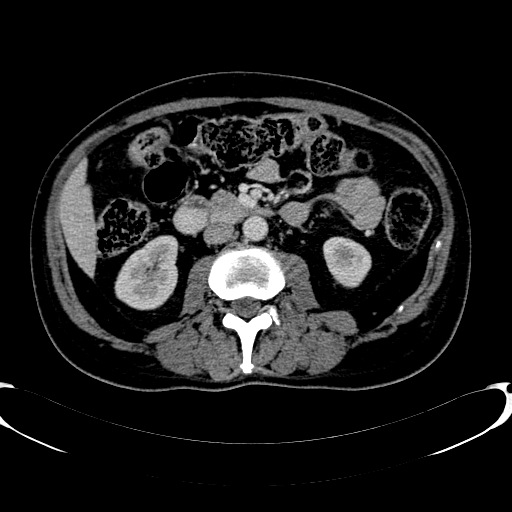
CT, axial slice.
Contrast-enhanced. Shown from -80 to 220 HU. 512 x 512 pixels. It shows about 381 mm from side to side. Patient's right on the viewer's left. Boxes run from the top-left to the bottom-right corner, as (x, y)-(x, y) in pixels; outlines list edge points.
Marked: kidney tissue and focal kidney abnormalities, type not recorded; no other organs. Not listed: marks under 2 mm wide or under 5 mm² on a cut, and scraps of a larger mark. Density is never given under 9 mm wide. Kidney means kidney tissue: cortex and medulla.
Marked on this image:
Right kidney tissue: (114, 233)-(181, 312). The left renal parenchyma is at (321, 235)-(374, 291); the slice crosses its lower pole.
No lesion is recorded in either kidney on this cut.